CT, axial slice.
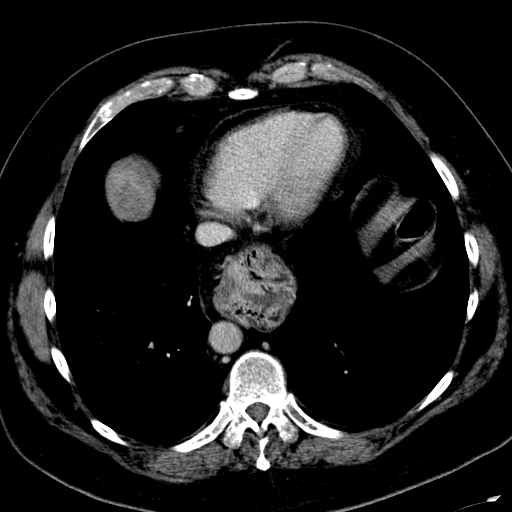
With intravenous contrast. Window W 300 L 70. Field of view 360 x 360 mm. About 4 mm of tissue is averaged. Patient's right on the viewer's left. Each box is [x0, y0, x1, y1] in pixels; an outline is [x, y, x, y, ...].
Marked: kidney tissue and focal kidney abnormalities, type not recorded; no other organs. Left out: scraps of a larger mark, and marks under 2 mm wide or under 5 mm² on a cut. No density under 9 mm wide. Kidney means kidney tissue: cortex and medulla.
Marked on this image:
No kidney is on this slice, which lies roughly 7 cm above the level of the kidneys.